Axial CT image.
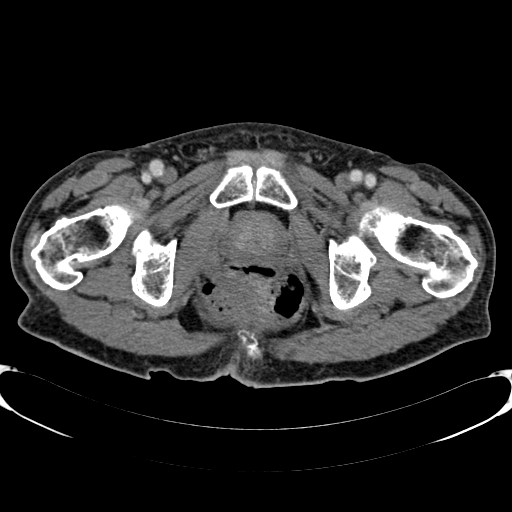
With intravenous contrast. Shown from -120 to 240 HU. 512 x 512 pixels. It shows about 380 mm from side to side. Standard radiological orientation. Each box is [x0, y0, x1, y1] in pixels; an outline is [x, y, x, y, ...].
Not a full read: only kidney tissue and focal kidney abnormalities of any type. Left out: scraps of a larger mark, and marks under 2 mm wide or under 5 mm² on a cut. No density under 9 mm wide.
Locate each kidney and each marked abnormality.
The slice lies below the level of the kidneys, by about 22 cm; no kidney tissue is cut.